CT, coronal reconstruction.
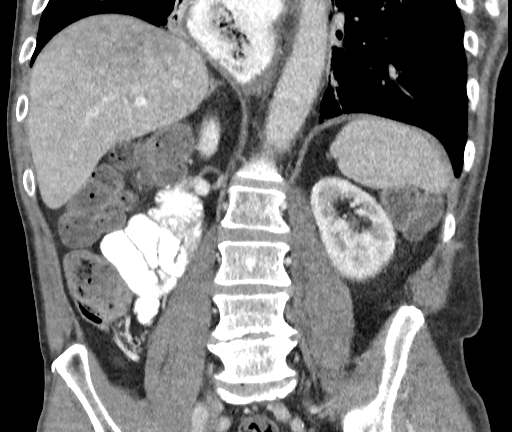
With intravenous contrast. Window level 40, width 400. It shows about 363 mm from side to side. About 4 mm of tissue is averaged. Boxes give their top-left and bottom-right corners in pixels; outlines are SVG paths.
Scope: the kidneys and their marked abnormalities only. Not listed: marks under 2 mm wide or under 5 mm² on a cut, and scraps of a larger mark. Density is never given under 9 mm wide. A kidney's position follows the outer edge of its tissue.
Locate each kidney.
The right renal parenchyma is at x1=197 y1=119 x2=221 y2=157. Left kidney tissue: x1=309 y1=175 x2=397 y2=282.
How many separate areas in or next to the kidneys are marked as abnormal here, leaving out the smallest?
None.
No focal abnormality is marked in either kidney on this image.